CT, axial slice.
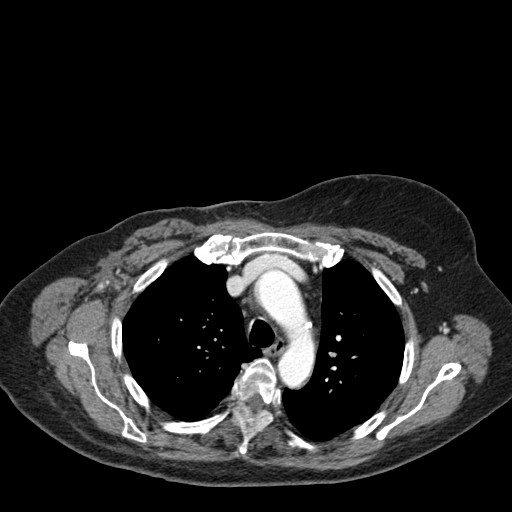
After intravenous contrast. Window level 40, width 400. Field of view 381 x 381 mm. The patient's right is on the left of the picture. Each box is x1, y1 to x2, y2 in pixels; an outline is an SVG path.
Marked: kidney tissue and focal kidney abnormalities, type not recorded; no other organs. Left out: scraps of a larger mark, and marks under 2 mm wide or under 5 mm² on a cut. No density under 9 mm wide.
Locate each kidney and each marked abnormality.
This slice is roughly 15 cm above the level of the kidneys and shows no kidney.